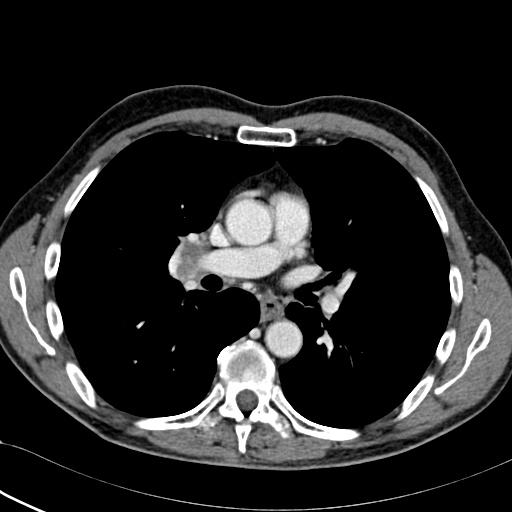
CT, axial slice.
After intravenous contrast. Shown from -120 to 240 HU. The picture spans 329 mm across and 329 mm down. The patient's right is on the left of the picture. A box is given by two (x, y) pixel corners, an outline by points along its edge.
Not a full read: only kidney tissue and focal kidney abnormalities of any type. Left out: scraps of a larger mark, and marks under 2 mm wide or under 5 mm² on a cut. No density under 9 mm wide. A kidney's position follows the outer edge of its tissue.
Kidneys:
The slice lies above the level of the kidney, by roughly 14 cm; no kidney tissue is cut.